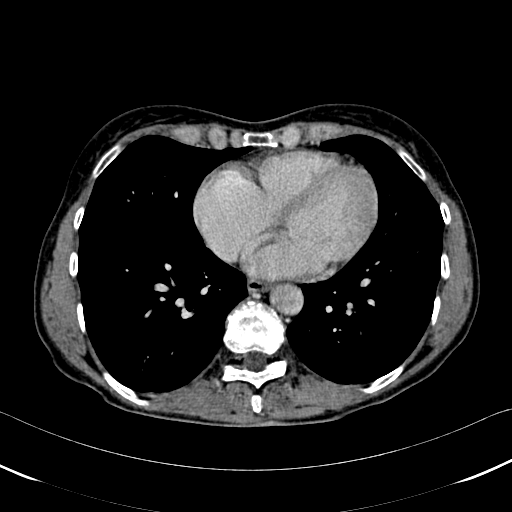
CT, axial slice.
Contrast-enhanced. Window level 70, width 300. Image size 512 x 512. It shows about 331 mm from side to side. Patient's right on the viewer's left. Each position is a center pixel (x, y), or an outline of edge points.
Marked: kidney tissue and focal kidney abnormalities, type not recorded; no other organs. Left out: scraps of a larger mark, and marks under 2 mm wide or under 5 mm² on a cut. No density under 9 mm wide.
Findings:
This slice is roughly 9 cm above the level of the kidneys and shows no kidney.